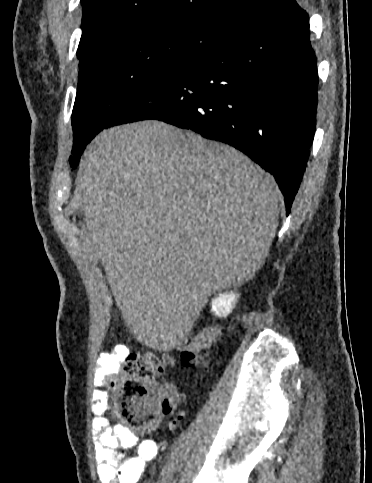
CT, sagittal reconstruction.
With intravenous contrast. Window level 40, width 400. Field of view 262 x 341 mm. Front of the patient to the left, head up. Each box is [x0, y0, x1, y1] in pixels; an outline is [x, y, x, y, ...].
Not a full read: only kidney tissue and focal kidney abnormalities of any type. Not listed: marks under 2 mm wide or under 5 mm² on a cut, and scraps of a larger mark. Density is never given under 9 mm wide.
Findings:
Right kidney tissue: [209, 291, 240, 320].
No focal abnormality is marked in the right kidney on this image.